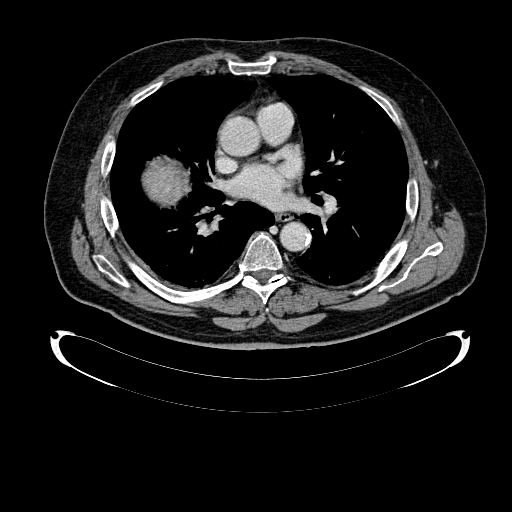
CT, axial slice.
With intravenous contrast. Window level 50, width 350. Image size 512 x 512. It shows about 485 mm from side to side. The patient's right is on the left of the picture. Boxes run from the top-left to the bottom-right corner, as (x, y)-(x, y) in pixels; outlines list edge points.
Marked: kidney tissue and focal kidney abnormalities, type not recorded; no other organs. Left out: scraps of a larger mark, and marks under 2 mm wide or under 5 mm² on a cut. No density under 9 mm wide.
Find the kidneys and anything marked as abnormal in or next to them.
The slice lies above the level of the kidneys, by about 13 cm; no kidney tissue is cut.